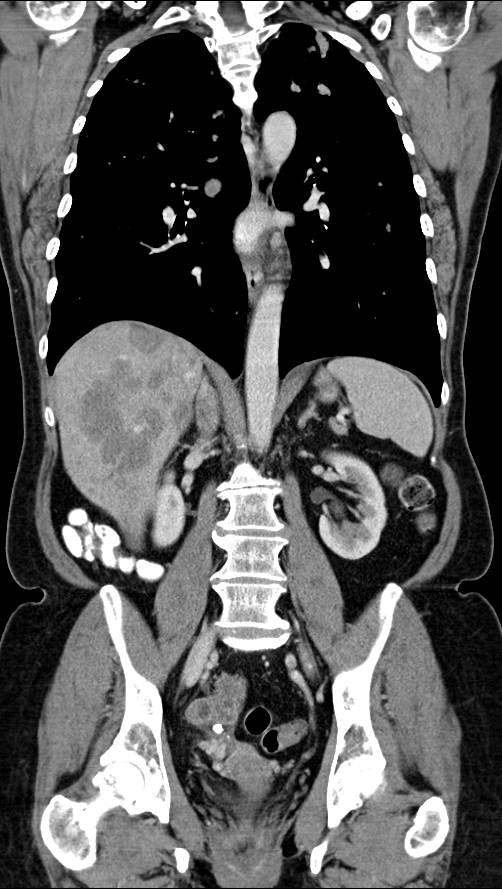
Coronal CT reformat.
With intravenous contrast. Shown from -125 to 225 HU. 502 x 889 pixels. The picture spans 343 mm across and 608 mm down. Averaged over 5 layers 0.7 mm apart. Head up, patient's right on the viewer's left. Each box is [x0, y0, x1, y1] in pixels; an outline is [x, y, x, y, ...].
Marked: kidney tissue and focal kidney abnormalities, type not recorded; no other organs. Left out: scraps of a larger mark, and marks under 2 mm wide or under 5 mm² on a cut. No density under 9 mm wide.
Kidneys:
The right renal parenchyma is at [153, 473, 187, 548]. The left renal parenchyma is at [317, 453, 387, 562].
No focal abnormality is marked in either kidney on this image.